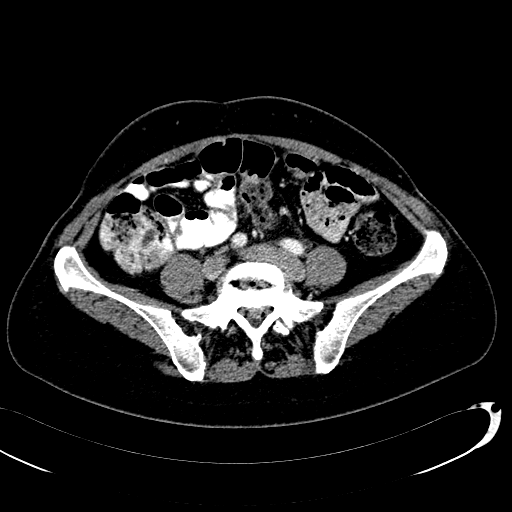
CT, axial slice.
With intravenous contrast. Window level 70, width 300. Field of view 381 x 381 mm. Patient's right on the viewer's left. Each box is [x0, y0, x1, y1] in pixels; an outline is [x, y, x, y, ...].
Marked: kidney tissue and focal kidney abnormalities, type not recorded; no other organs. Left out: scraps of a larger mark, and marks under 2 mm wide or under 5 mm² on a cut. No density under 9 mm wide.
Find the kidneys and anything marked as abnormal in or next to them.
The slice lies below the level of the kidneys, by about 5 cm; no kidney tissue is cut.